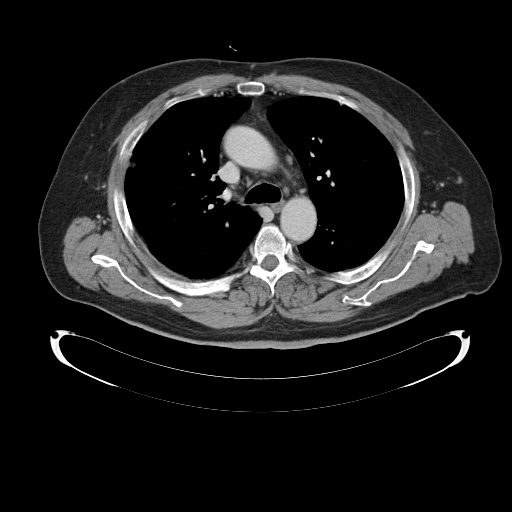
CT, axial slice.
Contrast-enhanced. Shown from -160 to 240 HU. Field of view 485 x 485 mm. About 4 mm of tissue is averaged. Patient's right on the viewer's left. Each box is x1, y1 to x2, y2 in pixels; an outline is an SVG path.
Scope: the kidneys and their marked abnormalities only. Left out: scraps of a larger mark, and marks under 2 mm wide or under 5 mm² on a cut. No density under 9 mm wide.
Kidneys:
The slice lies above the level of the kidneys, by about 18 cm; no kidney tissue is cut.